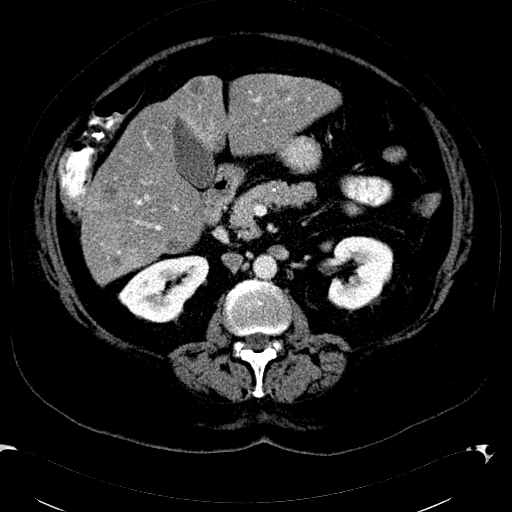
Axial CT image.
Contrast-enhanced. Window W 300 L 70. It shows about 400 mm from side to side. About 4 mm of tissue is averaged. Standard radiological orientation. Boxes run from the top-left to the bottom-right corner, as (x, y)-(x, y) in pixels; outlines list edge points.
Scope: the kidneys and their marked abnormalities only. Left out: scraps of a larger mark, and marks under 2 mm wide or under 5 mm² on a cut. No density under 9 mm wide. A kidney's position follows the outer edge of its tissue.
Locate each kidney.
Right kidney (117, 254)-(211, 325). Left kidney tissue: (327, 235)-(395, 312), cut through its interpolar region.
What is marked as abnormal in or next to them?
No focal abnormality is recorded in either kidney on this cut.